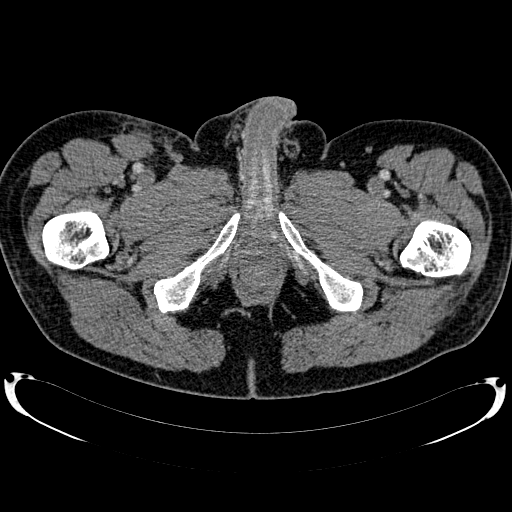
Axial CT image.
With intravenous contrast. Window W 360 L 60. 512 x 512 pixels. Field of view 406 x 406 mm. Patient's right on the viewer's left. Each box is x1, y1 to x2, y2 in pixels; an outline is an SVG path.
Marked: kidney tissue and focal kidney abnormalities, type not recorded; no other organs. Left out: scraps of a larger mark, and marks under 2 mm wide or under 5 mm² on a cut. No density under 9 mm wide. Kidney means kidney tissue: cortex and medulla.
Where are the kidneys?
No kidney is on this slice, which lies roughly 24 cm below the level of the kidneys.
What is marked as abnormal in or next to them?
None.